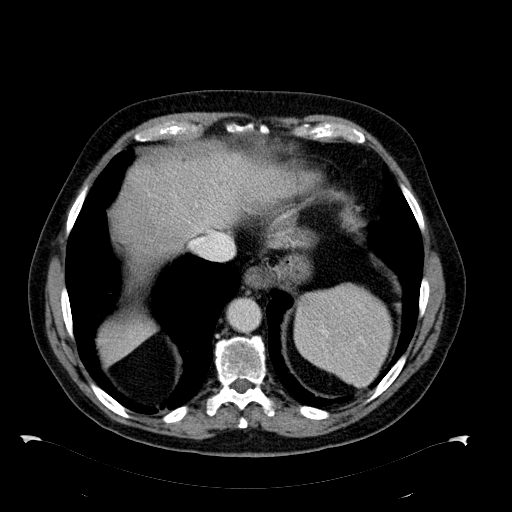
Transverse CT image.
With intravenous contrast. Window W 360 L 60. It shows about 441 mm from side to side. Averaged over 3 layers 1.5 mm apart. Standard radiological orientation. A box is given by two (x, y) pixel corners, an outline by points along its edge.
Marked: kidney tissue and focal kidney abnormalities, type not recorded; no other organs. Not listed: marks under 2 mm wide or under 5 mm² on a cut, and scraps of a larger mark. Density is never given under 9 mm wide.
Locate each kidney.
This slice is about 3 cm above the level of the kidneys and shows no kidney.
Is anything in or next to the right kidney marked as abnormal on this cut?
No.
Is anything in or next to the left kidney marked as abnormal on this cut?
No.